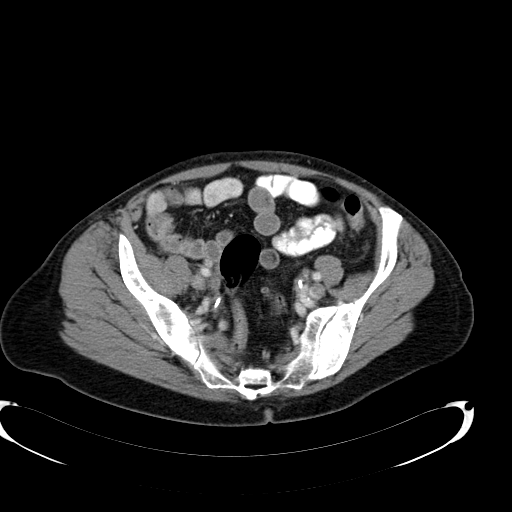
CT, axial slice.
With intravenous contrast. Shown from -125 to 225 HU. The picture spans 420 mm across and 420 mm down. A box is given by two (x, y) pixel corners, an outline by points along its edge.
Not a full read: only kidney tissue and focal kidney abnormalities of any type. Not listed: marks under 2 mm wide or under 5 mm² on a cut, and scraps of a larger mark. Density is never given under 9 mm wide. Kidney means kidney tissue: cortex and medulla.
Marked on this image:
This slice is roughly 11 cm below the level of the kidneys and shows no kidney.